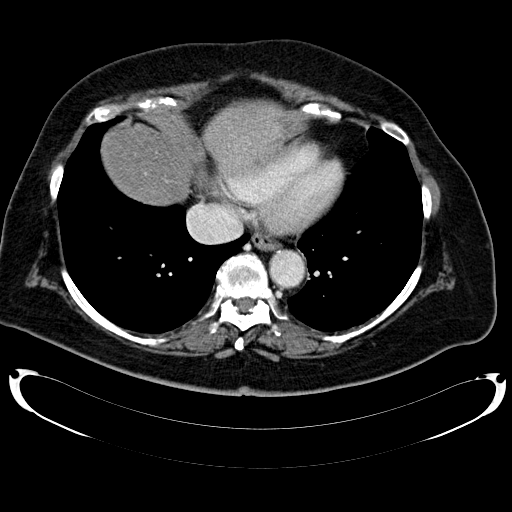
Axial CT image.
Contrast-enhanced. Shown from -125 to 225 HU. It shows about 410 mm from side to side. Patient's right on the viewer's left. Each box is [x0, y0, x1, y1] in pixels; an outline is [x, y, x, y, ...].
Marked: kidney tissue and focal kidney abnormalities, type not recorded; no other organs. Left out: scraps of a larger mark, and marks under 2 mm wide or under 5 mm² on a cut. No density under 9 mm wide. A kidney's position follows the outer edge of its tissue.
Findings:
No kidney is on this slice, which lies roughly 11 cm above the level of the kidney.